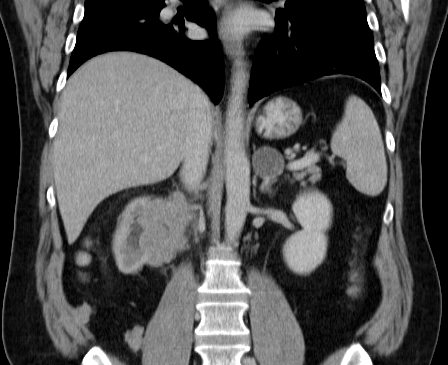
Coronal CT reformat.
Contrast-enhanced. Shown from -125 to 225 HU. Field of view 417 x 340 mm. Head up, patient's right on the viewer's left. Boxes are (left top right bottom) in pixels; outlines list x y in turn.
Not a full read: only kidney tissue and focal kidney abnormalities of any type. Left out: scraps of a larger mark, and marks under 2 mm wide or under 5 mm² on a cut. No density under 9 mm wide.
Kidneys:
Right kidney tissue: in two parts, outline (142 196 150 197 152 201 157 201 159 203 157 207 153 209 154 211 150 212 153 215 150 217 150 219 148 220 149 222 146 224 151 228 147 230 147 239 149 245 146 247 149 248 149 261 152 265 150 266 145 264 138 272 125 274 123 272 120 272 117 266 114 256 113 244 118 222 123 211 130 202) and (183 201 192 226). Left kidney tissue: (282 190 334 274).
Focal abnormality of the right kidney, medial part, 72 mm, outline (170 192 181 192 185 199 187 206 185 222 188 225 185 227 186 227 184 231 186 236 181 238 184 239 183 245 178 254 174 256 170 262 162 265 153 265 149 262 149 249 145 248 149 243 147 240 147 229 151 227 148 225 146 225 149 221 147 219 149 219 152 215 150 211 152 211 153 208 158 205 158 201 166 200 170 196); attenuation near 65 HU, close to the kidney tissue beside it (about 65 HU).
The left kidney shows no marked focal abnormality here.